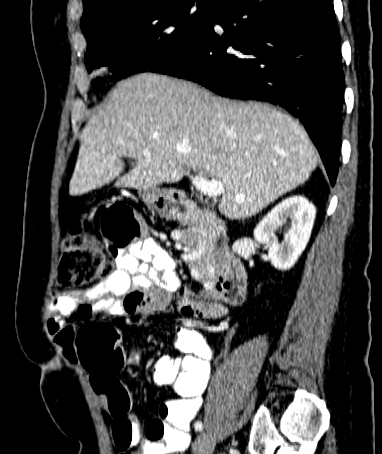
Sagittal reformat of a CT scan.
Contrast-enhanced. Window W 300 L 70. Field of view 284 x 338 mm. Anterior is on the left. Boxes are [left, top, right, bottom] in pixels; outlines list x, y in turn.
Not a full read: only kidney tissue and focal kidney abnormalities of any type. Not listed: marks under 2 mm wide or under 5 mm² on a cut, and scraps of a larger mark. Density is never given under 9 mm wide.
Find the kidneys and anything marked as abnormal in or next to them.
Right kidney [252, 194, 317, 272].
No lesion is recorded in the right kidney on this cut.